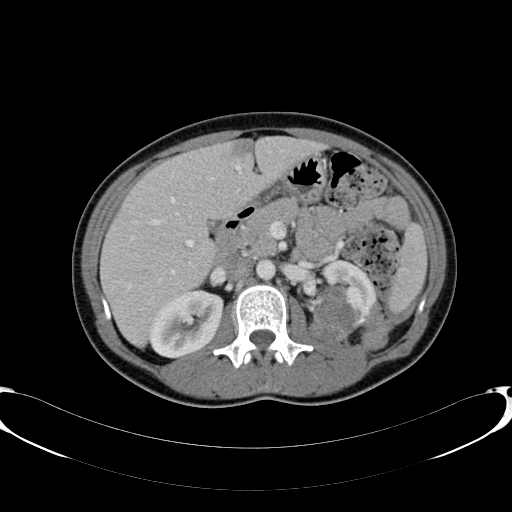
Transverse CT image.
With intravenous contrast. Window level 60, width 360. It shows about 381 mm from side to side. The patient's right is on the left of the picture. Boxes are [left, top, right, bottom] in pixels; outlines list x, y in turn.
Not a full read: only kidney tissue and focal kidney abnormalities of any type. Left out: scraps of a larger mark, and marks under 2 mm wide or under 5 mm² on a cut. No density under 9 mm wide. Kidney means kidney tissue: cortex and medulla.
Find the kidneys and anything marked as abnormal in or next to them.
The right renal parenchyma is at [147, 290, 225, 360]. Left kidney tissue: outline [335, 261, 351, 263, 360, 271, 365, 273, 366, 278, 370, 281, 374, 289, 374, 306, 371, 308, 368, 318, 363, 326, 354, 326, 356, 319, 356, 313, 354, 309, 346, 301, 345, 290, 342, 287, 330, 286, 324, 277, 327, 267, 332, 262].
64 mm abnormality of the left kidney, outline [324, 286, 338, 286, 343, 287, 345, 289, 346, 300, 354, 308, 356, 312, 356, 320, 353, 325, 354, 326, 362, 326, 368, 317, 371, 307, 374, 305, 375, 302, 379, 303, 381, 312, 384, 314, 386, 318, 392, 319, 395, 326, 393, 329, 389, 330, 391, 330, 388, 334, 387, 342, 384, 347, 376, 351, 366, 351, 361, 340, 362, 335, 364, 334, 363, 334, 367, 329, 365, 327, 362, 327, 357, 331, 353, 331, 350, 335, 337, 343, 322, 343, 317, 339, 314, 339, 309, 332, 309, 327, 313, 323, 314, 313, 316, 311, 317, 306, 320, 304, 320, 302, 323, 301, 323, 300, 320, 298, 320, 294]; mean about 60 HU, lower than the kidney tissue beside it (about 140 HU).
The right kidney shows no marked abnormality here.